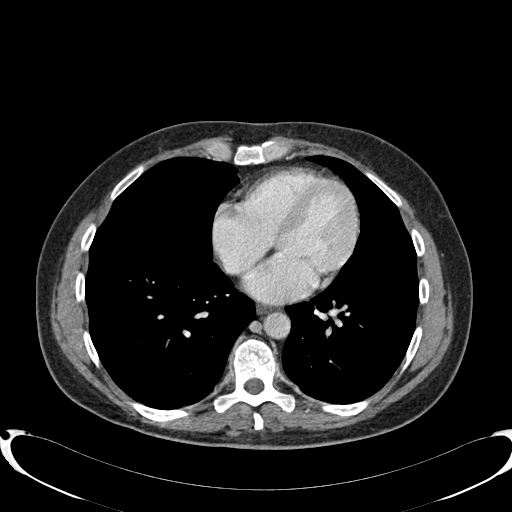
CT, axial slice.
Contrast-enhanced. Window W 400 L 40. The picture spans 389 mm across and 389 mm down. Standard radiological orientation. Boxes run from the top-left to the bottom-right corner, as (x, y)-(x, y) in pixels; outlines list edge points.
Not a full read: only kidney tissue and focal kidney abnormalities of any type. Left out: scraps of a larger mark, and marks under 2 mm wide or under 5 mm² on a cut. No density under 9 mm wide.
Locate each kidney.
No kidney is on this slice, which lies about 8 cm above the level of the kidneys.
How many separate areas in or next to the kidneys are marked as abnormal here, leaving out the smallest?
None.